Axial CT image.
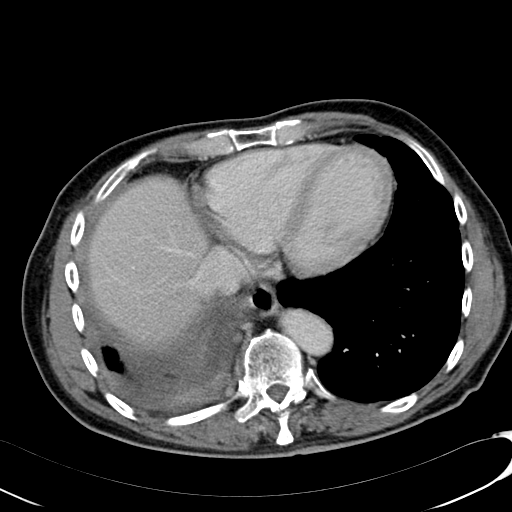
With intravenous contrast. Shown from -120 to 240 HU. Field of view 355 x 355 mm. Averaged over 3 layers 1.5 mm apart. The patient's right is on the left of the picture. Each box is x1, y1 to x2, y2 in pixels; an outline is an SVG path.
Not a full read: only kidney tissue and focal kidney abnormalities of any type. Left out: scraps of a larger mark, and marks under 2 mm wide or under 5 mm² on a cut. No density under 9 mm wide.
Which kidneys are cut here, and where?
The slice lies above the level of the kidneys, by roughly 6 cm; no kidney tissue is cut.
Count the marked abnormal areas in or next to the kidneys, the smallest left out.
None.